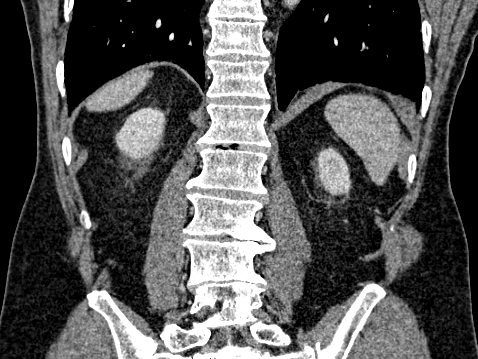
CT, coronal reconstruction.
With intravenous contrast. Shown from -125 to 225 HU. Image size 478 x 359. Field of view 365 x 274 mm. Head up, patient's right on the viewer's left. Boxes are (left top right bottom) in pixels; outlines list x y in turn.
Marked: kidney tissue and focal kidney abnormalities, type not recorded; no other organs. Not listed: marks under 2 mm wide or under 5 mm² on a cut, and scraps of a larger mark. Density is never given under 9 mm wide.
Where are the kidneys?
Right kidney tissue: (114 104 166 163). Left kidney (315 146 353 198).
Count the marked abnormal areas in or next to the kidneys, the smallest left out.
None.
No focal abnormality is recorded in either kidney on this cut.